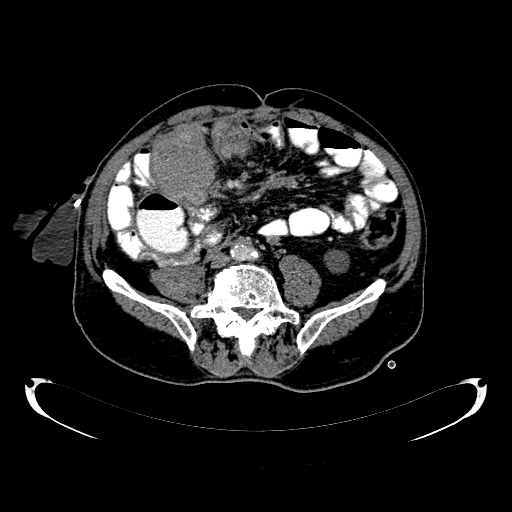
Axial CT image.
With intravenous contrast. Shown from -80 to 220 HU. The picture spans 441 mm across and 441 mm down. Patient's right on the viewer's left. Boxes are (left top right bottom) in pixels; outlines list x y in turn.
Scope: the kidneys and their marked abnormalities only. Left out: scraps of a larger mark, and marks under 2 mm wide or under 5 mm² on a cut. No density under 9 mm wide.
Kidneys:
No right kidney on this image. On the left, this cut meets only the focal lesion; it joins the kidney tissue on other slices.
- The left kidney has a focal lesion of 24 x 21 mm, at (322 248 351 275); average density 20 HU.